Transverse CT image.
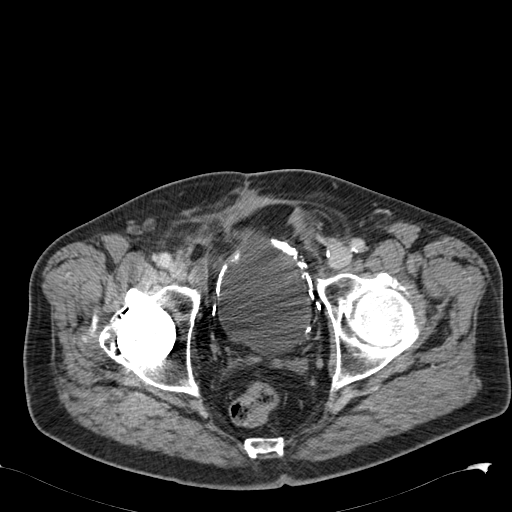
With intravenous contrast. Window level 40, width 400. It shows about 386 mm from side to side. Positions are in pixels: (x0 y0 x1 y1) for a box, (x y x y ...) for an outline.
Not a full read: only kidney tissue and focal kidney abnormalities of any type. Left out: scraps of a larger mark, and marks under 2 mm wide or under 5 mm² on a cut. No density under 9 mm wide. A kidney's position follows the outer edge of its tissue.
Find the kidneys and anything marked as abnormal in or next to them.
This slice is roughly 13 cm below the level of the kidney and shows no kidney.